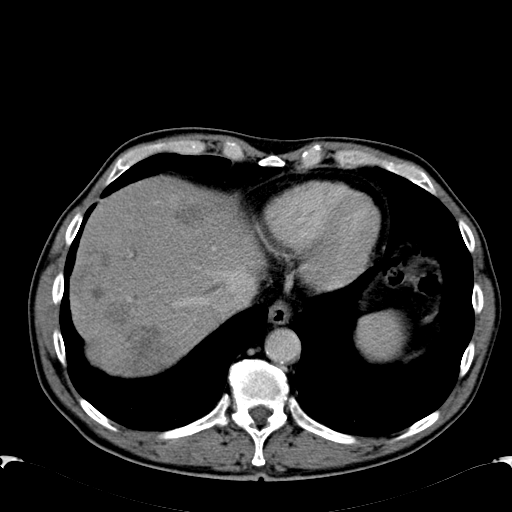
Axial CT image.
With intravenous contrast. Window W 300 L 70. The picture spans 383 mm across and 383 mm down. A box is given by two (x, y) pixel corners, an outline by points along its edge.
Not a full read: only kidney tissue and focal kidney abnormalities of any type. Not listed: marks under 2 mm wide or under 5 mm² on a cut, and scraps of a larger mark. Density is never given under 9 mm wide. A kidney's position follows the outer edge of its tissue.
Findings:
The slice lies above the level of the kidneys, by roughly 3 cm; no kidney tissue is cut.